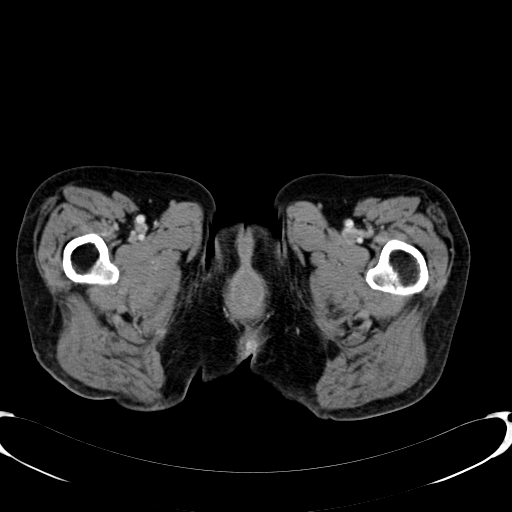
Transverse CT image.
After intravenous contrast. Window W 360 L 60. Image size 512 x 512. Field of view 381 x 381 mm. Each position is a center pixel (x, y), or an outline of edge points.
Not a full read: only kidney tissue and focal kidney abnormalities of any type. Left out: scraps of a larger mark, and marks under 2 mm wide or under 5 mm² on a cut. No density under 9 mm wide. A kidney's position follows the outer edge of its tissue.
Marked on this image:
This slice is roughly 21 cm below the level of the kidney and shows no kidney.